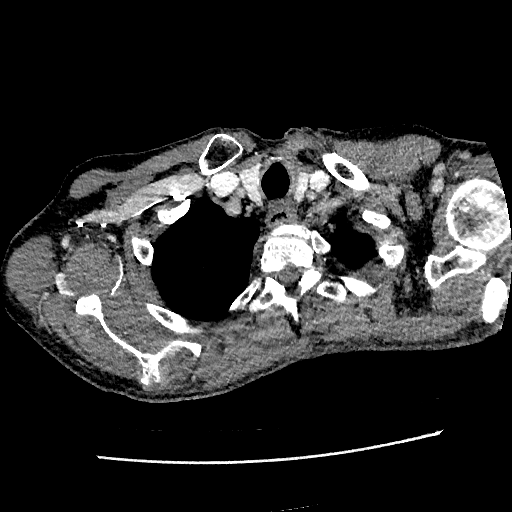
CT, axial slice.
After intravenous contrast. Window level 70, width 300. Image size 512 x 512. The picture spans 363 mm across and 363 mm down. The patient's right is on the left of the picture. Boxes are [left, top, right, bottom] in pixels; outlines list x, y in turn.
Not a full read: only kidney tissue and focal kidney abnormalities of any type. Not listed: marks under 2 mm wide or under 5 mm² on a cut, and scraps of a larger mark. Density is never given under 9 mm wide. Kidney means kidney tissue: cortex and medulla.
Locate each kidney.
The slice lies above the level of the kidneys, by roughly 21 cm; no kidney tissue is cut.
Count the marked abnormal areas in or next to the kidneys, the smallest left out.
None.